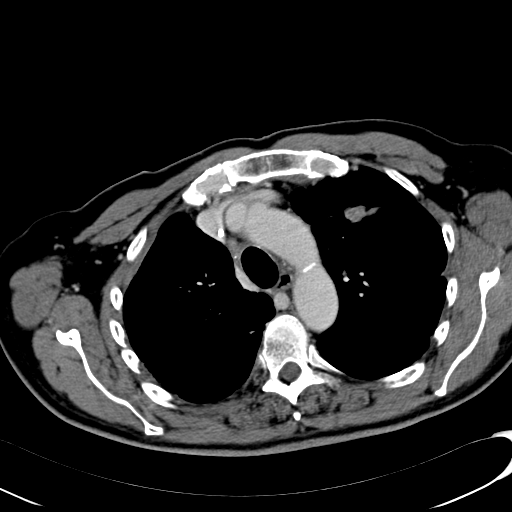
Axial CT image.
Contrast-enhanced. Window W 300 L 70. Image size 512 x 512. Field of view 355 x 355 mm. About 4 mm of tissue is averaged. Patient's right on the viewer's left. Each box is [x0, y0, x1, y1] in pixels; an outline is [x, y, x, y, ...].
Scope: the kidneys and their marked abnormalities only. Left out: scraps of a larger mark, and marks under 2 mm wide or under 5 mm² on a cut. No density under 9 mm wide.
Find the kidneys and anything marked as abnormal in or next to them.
The slice lies above the level of the kidneys, by about 19 cm; no kidney tissue is cut.